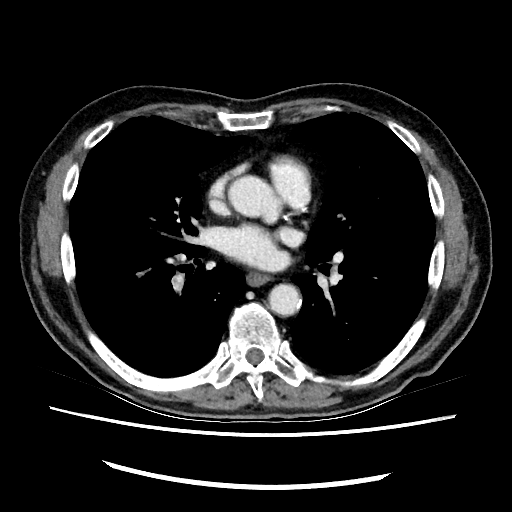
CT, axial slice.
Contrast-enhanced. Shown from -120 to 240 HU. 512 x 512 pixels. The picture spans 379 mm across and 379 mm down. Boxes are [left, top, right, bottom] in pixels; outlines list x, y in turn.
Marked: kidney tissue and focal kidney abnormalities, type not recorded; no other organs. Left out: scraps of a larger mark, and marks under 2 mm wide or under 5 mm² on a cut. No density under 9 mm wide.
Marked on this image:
No kidney is on this slice, which lies roughly 13 cm above the level of the kidneys.